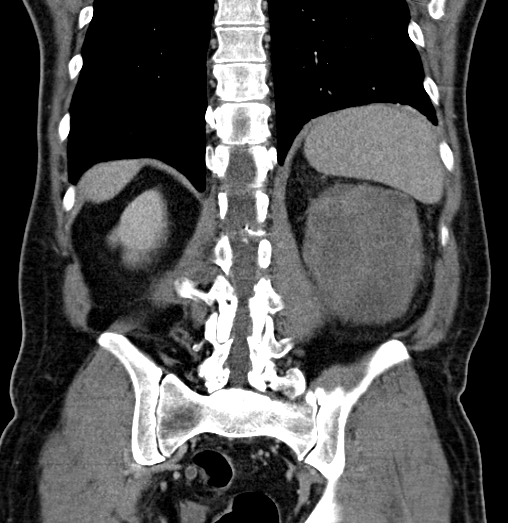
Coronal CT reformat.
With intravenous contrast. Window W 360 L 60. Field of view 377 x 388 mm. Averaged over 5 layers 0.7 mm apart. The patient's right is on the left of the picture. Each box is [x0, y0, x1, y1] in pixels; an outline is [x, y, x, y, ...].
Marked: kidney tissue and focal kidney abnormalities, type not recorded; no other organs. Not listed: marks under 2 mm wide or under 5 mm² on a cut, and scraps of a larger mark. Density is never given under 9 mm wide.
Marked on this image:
Right kidney tissue: outline [147, 191, 159, 192, 159, 197, 166, 205, 163, 211, 167, 217, 167, 225, 162, 233, 161, 240, 153, 254, 148, 256, 136, 256, 129, 253, 125, 244, 121, 240, 113, 239, 113, 233, 121, 225, 121, 217, 128, 205]. Left kidney tissue: outline [355, 184, 371, 184, 381, 186, 409, 198, 411, 201, 411, 206, 420, 223, 424, 239, 424, 249, 421, 273, 417, 282, 407, 281, 396, 275, 394, 273, 393, 265, 383, 258, 375, 257, 360, 262, 357, 266, 352, 282, 352, 296, 340, 305, 346, 314, 343, 318, 331, 311, 327, 305, 322, 290, 305, 260, 300, 243, 306, 221, 314, 203, 329, 190].
[{"finding": "focal abnormality", "kidney": "left", "site": "lateral part", "size": "58 mm", "density": "about 20 HU inside, close to the kidney tissue beside it (about 35 HU)", "location": "outline [371, 257, 382, 257, 391, 261, 393, 263, 394, 272, 396, 274, 416, 284, 411, 305, 407, 311, 402, 316, 385, 323, 360, 323, 351, 320, 340, 306, 342, 302, 352, 295, 352, 281, 357, 264]"}]
The right kidney shows no marked focal abnormality here.